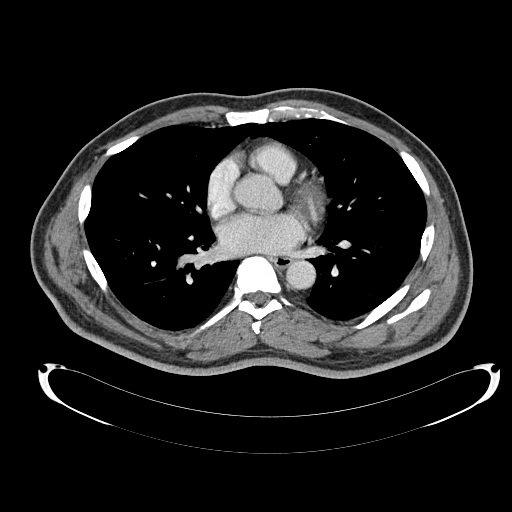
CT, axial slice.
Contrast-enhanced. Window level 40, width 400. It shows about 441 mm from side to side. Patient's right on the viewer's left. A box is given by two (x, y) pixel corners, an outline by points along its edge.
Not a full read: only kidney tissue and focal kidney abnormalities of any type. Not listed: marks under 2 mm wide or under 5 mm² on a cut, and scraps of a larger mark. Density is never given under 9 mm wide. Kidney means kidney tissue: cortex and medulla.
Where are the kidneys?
The slice lies above the level of the kidneys, by about 11 cm; no kidney tissue is cut.
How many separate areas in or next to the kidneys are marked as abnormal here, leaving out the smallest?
None.